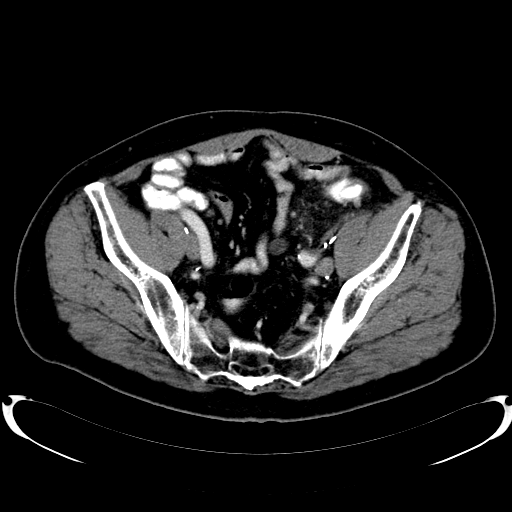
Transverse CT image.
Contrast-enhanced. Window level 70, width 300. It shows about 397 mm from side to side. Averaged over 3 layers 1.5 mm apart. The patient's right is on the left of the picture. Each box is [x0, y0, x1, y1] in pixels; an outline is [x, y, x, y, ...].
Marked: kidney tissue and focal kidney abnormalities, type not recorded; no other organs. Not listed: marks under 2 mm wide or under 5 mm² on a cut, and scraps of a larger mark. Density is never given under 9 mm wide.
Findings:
The slice lies below the level of the kidneys, by about 10 cm; no kidney tissue is cut.